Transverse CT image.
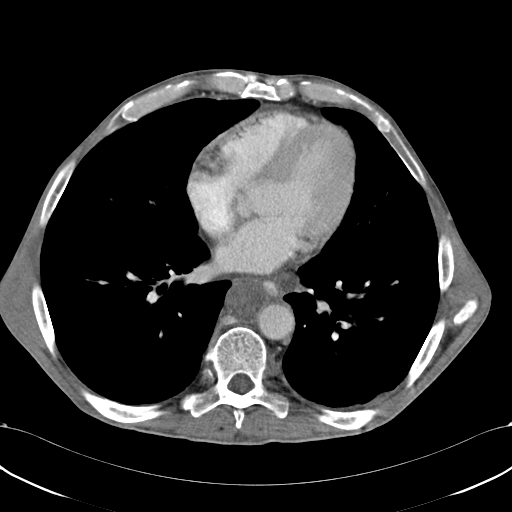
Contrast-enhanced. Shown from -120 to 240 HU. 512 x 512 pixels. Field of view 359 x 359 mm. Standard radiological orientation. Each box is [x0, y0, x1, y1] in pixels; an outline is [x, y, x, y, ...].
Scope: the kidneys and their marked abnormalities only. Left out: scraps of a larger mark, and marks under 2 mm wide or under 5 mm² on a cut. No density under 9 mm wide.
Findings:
No kidney is on this slice, which lies about 14 cm above the level of the kidney.